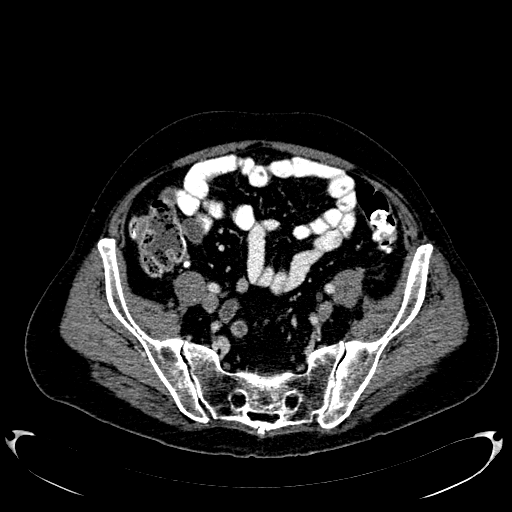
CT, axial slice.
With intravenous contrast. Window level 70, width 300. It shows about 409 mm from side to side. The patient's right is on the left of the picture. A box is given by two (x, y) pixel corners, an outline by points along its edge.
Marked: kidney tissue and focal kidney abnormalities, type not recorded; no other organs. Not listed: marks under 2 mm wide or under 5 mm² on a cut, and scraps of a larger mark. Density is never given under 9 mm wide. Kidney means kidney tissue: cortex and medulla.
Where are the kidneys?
The slice lies below the level of the kidneys, by roughly 10 cm; no kidney tissue is cut.
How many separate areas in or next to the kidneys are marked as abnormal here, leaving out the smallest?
None.